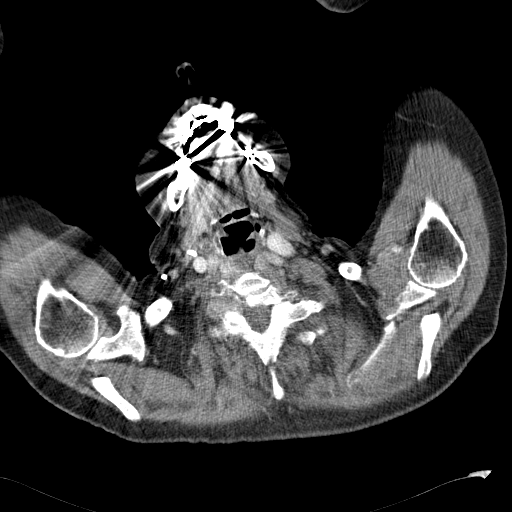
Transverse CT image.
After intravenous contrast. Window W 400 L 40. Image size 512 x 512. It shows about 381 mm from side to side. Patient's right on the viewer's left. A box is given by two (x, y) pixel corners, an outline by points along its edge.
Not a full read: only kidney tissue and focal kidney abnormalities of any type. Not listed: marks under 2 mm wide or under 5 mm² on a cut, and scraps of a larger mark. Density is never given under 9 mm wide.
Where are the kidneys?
The slice lies above the level of the kidneys, by roughly 22 cm; no kidney tissue is cut.
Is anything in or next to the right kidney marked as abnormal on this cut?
No.
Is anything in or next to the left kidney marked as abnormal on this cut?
No.